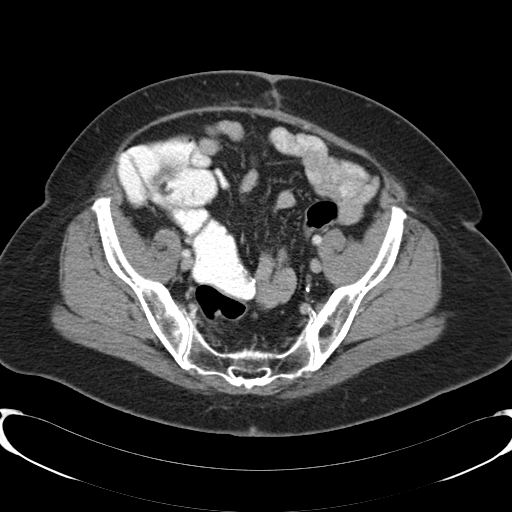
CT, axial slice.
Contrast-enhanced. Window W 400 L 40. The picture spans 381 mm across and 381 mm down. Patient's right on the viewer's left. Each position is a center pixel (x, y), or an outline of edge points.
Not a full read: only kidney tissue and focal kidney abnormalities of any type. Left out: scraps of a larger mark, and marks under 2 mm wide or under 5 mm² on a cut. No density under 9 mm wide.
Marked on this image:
This slice is about 9 cm below the level of the kidneys and shows no kidney.